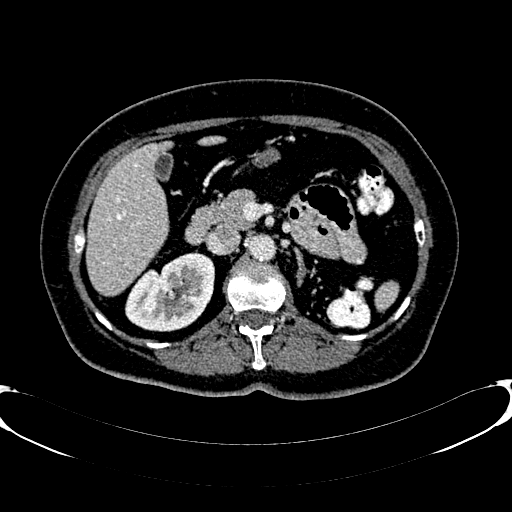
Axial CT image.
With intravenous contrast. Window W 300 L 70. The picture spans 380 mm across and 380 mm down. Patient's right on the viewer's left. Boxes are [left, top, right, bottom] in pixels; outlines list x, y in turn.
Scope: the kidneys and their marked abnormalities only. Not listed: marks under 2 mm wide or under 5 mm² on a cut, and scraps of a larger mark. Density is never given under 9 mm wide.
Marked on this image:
Right kidney [123, 251, 217, 334]; the slice crosses its upper pole. There is no left kidney.
No focal abnormality is marked in the right kidney on this image.